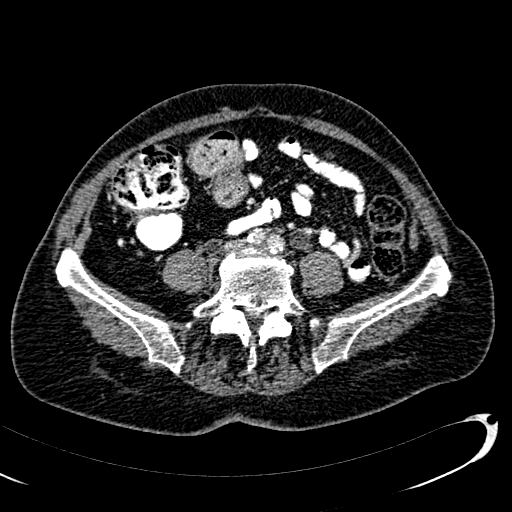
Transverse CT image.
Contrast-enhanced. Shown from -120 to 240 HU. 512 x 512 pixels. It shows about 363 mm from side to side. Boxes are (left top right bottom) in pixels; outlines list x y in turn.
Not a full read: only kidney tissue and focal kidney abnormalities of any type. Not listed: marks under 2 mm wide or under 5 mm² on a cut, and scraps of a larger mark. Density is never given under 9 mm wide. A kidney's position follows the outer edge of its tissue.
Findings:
The slice lies below the level of the kidneys, by less than 3 cm; no kidney tissue is cut.